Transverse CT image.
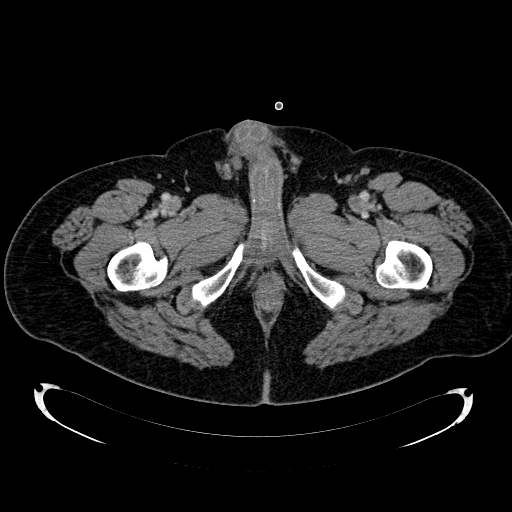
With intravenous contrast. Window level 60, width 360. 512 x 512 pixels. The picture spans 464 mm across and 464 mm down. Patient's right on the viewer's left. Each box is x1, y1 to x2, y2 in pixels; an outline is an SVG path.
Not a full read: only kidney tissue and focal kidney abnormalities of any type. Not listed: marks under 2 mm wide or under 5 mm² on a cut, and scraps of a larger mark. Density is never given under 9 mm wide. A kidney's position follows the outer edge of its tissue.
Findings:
This slice is about 25 cm below the level of the kidneys and shows no kidney.